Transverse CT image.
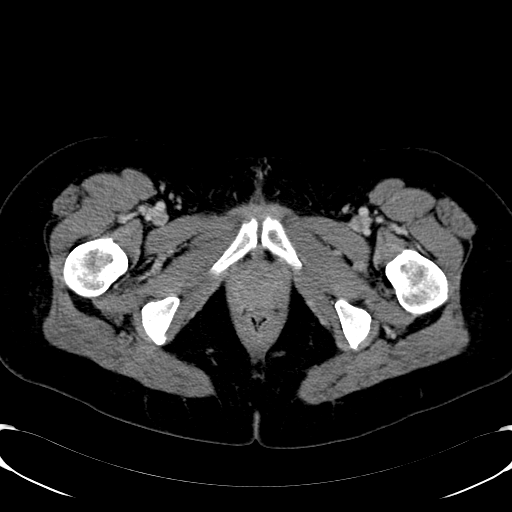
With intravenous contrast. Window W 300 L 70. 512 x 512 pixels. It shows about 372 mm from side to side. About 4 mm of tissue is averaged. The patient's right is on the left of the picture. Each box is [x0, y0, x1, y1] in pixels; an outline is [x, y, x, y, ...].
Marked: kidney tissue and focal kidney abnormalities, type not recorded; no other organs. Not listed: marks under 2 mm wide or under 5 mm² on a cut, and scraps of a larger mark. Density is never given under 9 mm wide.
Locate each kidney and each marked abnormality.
This slice is roughly 19 cm below the level of the kidneys and shows no kidney.